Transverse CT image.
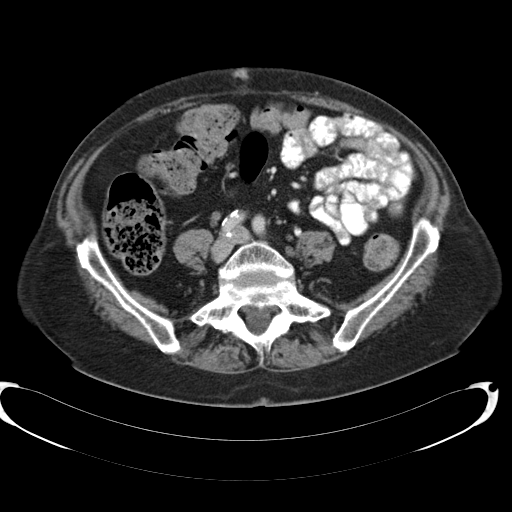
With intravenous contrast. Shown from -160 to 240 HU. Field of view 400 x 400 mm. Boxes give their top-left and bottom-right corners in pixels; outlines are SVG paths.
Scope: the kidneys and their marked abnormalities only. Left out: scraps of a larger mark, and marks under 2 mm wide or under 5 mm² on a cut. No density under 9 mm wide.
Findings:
The slice lies below the level of the kidneys, by less than 3 cm; no kidney tissue is cut.